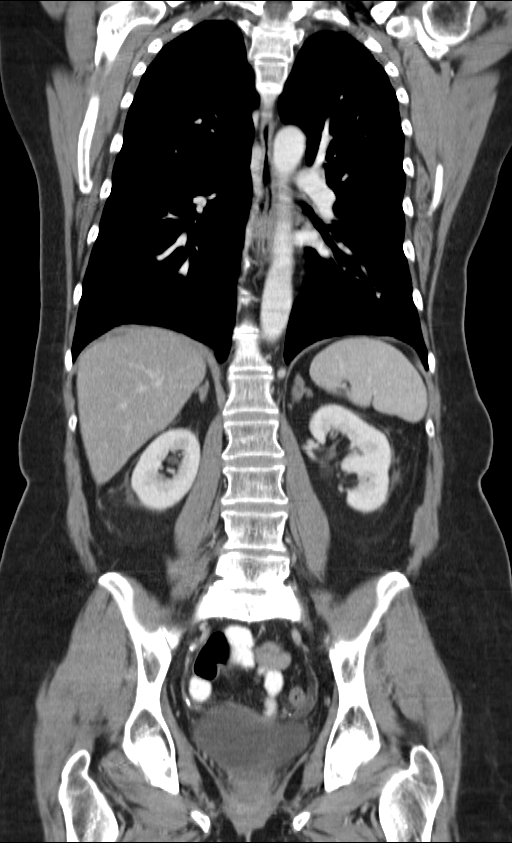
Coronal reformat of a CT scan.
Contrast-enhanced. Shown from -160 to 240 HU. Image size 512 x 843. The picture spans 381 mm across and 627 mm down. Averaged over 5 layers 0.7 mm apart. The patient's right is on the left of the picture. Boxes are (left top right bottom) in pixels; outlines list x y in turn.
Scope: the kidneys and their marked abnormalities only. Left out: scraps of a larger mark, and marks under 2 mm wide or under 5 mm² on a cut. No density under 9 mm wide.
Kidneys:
The right renal parenchyma is at (130 427 203 512). Left kidney tissue: (308 403 393 514).
No lesion is recorded in either kidney on this cut.